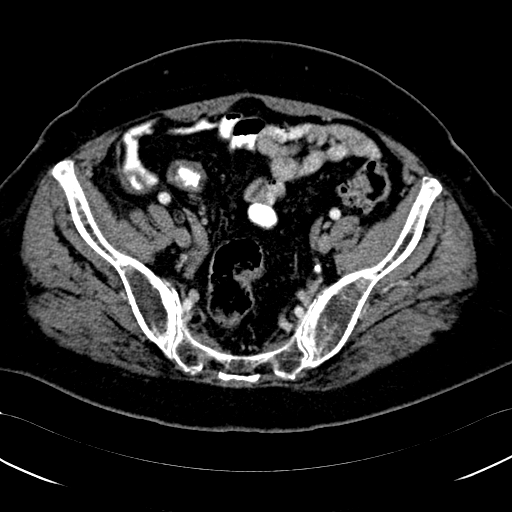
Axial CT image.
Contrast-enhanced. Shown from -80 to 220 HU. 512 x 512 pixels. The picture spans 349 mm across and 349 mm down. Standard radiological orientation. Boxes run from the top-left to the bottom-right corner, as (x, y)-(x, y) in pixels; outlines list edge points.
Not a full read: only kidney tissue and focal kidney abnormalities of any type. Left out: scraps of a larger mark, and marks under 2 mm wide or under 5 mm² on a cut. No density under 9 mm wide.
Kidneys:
No kidney is on this slice, which lies about 9 cm below the level of the kidneys.